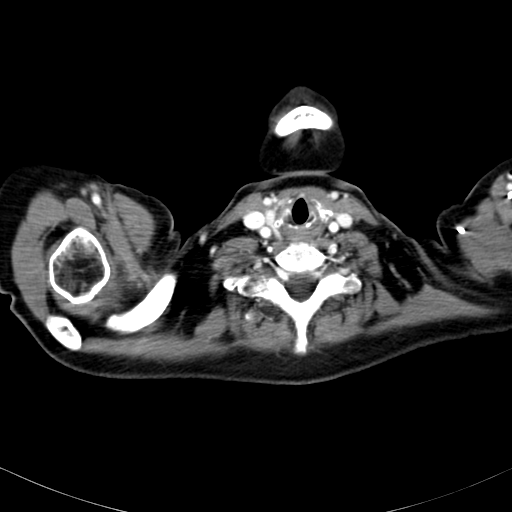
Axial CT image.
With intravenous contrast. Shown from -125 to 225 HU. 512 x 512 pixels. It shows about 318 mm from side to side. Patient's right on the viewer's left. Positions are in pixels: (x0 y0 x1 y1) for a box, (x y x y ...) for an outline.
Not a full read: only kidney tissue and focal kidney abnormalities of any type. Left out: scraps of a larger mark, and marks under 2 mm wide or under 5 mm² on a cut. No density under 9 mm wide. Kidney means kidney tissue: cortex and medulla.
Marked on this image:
This slice is roughly 26 cm above the level of the kidneys and shows no kidney.